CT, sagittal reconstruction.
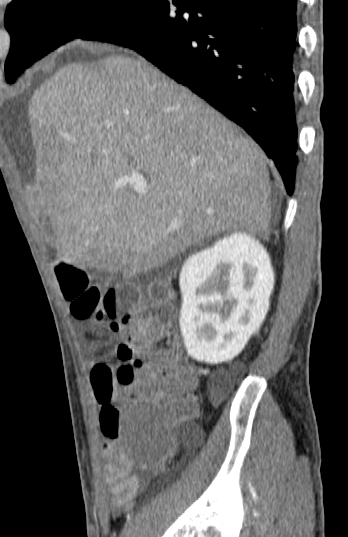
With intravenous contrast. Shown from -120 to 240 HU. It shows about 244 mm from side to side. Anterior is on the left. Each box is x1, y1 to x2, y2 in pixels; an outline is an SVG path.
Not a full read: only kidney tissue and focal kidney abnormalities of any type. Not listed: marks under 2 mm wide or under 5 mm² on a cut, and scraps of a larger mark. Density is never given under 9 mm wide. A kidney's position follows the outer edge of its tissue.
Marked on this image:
Right kidney tissue: x1=178 y1=229 x2=275 y2=364.
No focal abnormality is marked in the right kidney on this image.